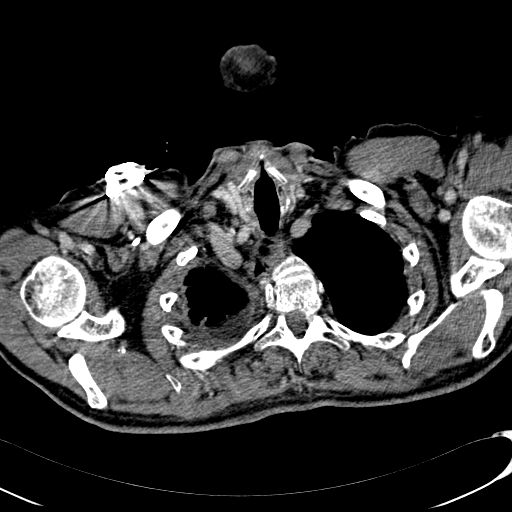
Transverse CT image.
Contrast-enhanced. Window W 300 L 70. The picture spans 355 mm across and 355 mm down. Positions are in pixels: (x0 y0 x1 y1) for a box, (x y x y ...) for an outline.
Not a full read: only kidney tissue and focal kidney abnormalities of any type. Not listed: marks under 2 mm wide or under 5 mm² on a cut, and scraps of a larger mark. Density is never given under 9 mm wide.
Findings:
This slice is about 24 cm above the level of the kidneys and shows no kidney.